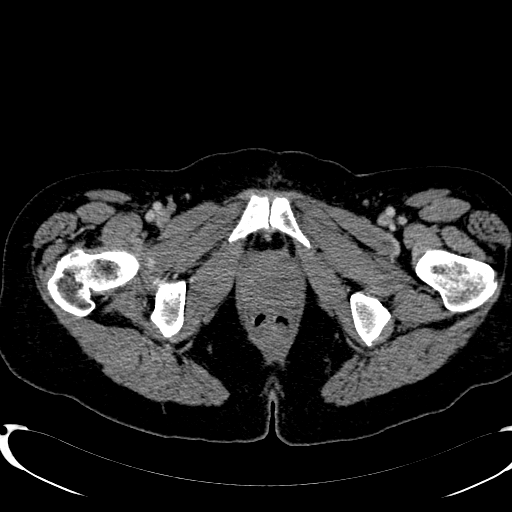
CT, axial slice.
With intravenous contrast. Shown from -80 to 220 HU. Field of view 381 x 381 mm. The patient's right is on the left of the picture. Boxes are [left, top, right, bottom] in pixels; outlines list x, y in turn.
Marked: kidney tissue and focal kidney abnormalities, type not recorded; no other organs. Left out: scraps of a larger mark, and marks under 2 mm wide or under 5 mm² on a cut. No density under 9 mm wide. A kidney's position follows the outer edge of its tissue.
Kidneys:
No kidney is on this slice, which lies about 19 cm below the level of the kidneys.